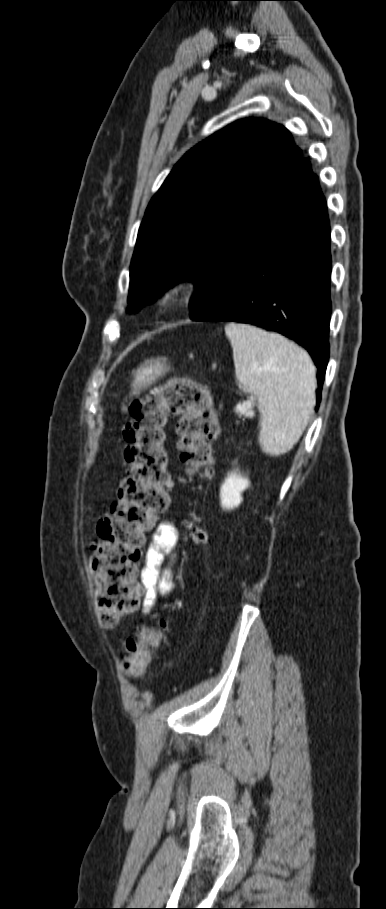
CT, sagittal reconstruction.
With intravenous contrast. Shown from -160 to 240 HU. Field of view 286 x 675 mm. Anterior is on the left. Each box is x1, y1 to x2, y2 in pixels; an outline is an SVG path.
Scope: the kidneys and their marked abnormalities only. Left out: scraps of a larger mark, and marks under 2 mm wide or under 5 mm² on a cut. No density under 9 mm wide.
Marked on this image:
Left kidney tissue: x1=218 y1=469 x2=251 y2=513.
The left kidney shows no marked focal abnormality here.